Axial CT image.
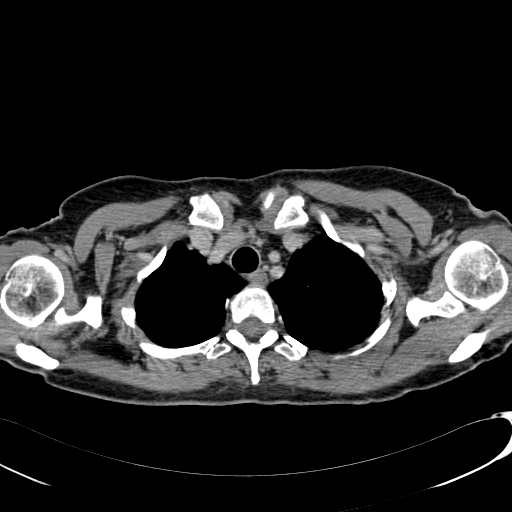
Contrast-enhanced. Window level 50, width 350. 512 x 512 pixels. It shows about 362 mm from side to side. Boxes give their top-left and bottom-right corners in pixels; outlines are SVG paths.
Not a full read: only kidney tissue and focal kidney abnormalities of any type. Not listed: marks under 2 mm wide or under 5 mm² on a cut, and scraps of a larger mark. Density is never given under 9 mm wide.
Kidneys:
This slice is roughly 19 cm above the level of the kidneys and shows no kidney.